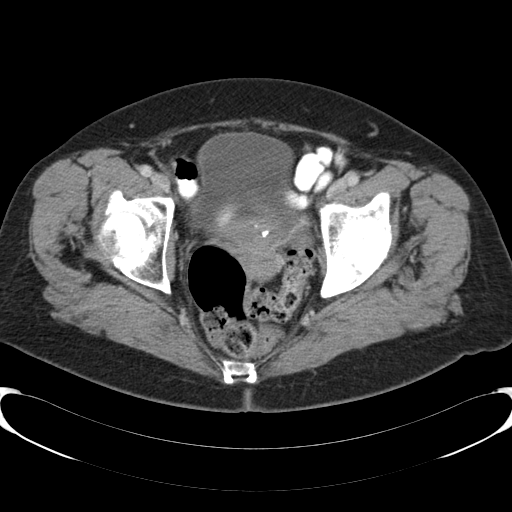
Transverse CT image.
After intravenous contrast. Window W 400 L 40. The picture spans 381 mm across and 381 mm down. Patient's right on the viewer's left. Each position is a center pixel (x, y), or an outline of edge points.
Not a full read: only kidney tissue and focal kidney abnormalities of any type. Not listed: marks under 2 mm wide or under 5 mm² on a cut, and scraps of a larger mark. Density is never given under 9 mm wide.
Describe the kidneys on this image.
The slice lies below the level of the kidneys, by about 12 cm; no kidney tissue is cut.